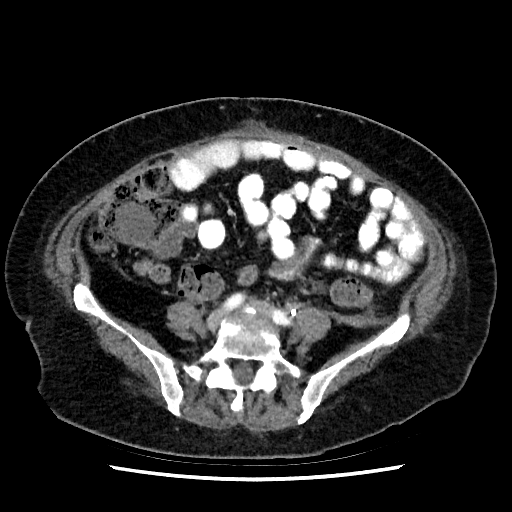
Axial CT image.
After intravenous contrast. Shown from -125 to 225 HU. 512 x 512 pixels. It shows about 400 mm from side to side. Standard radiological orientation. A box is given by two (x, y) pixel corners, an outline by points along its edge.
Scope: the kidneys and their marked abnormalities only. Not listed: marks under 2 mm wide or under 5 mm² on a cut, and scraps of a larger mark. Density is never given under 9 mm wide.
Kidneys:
The slice lies below the level of the kidneys, by about 4 cm; no kidney tissue is cut.